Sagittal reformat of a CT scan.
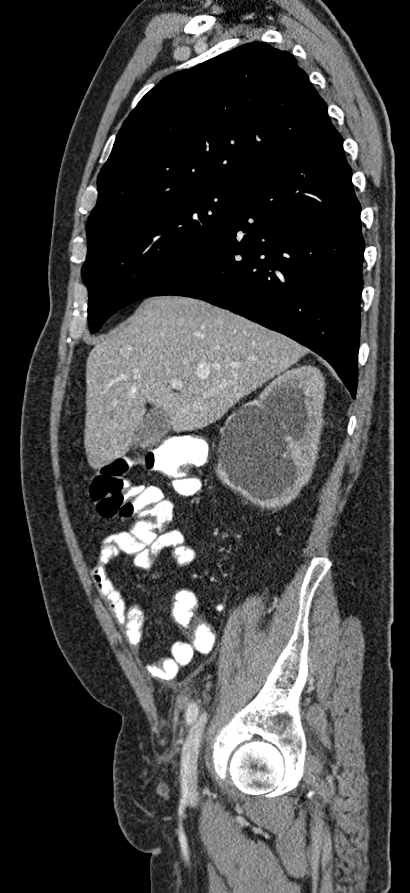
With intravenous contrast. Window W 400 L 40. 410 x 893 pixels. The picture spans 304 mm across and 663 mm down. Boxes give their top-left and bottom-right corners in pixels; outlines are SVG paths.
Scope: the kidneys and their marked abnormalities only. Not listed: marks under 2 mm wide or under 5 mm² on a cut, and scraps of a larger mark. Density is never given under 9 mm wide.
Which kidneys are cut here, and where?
Right kidney x1=246 y1=364 x2=327 y2=510.
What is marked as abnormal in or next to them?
No focal abnormality is marked in the right kidney on this image.